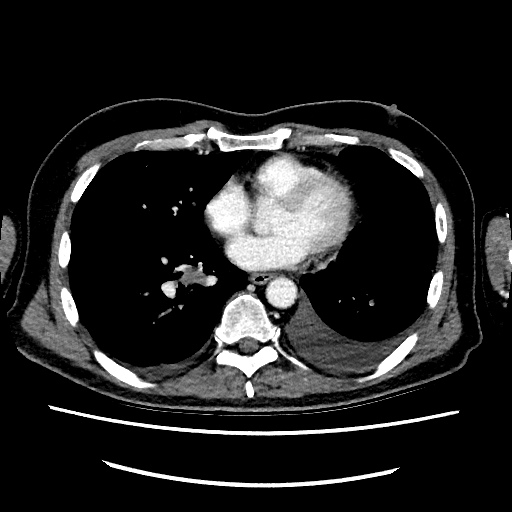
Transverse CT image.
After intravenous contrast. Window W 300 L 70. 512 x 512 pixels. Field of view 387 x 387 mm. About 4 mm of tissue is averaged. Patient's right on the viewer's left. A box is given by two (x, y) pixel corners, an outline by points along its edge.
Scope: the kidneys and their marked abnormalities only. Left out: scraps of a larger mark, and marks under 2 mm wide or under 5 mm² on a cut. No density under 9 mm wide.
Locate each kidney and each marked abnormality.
No kidney is on this slice, which lies roughly 11 cm above the level of the kidney.